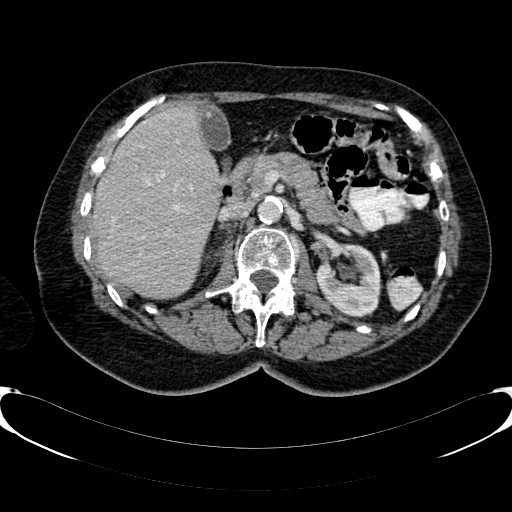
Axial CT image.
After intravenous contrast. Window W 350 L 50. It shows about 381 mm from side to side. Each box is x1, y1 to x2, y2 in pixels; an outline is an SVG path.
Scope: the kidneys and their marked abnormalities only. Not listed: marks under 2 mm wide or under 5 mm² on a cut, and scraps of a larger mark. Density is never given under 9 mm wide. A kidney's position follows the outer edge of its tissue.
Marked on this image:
This cut lies at the very end of the right kidney. Left kidney tissue: x1=315 y1=243 x2=383 y2=317.